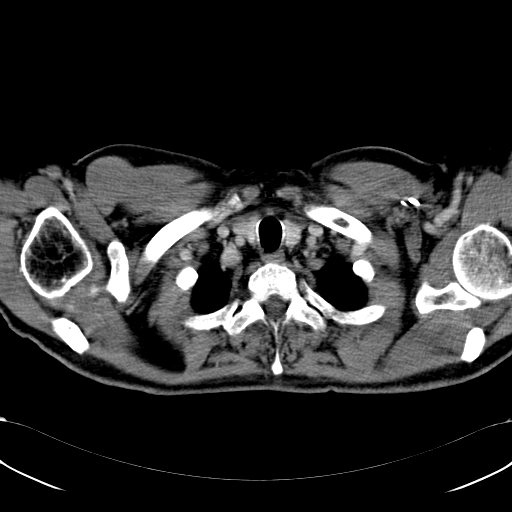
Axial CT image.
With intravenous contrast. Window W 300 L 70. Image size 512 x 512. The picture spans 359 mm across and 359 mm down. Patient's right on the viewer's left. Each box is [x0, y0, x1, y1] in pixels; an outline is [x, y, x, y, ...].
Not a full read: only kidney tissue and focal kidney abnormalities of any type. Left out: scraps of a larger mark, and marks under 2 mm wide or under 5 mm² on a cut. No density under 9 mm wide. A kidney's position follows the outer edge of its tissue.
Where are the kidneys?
No kidney is on this slice, which lies roughly 28 cm above the level of the kidneys.
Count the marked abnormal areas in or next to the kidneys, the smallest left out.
None.